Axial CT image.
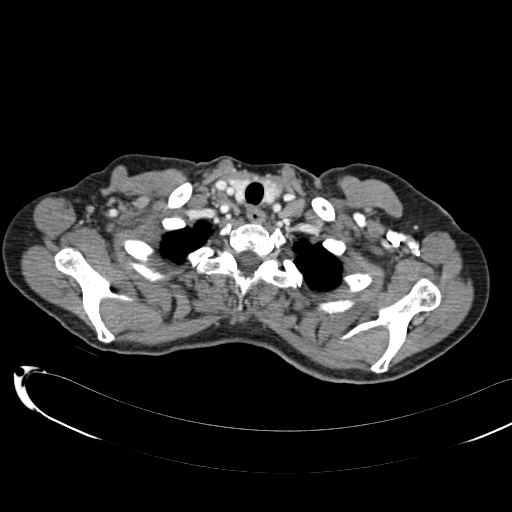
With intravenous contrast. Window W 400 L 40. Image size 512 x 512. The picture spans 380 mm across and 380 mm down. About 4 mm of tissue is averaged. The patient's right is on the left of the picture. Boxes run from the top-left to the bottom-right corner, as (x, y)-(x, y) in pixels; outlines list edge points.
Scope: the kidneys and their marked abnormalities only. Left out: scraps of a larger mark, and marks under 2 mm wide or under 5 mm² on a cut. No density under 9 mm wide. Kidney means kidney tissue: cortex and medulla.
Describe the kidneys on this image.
No kidney is on this slice, which lies roughly 23 cm above the level of the kidneys.